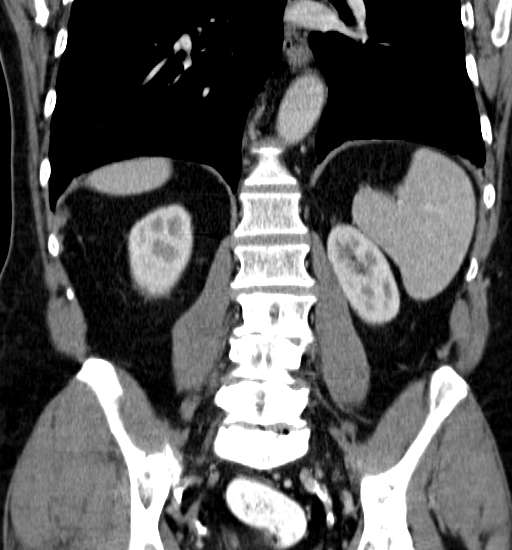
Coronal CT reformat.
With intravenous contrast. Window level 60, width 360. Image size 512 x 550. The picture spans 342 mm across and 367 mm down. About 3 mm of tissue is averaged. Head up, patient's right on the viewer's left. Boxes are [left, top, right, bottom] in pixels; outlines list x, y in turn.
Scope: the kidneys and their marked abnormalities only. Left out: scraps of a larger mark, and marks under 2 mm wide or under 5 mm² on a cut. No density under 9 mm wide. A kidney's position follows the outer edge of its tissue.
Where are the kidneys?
Right kidney [127, 202, 195, 298]. The left renal parenchyma is at [325, 222, 402, 326].
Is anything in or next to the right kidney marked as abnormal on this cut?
No. No focal abnormality is recorded in the right kidney on this cut.
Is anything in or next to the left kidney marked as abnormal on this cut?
None to list on this cut.